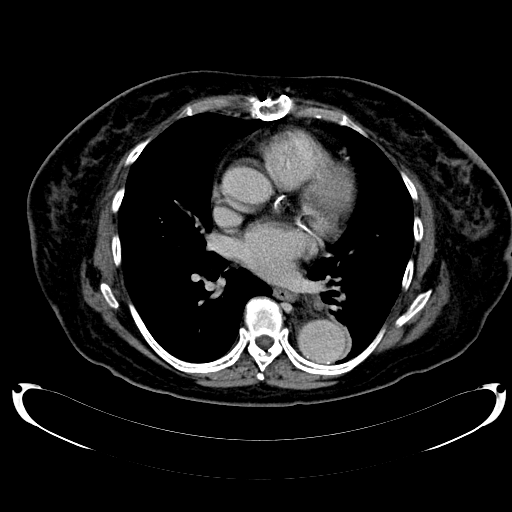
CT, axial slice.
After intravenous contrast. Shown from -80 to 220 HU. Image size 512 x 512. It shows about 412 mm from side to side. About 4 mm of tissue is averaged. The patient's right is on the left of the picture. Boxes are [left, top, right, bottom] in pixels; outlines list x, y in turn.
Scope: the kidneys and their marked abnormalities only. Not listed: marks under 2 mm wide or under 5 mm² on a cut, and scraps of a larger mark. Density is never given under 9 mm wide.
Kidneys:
No kidney is on this slice, which lies about 12 cm above the level of the kidneys.